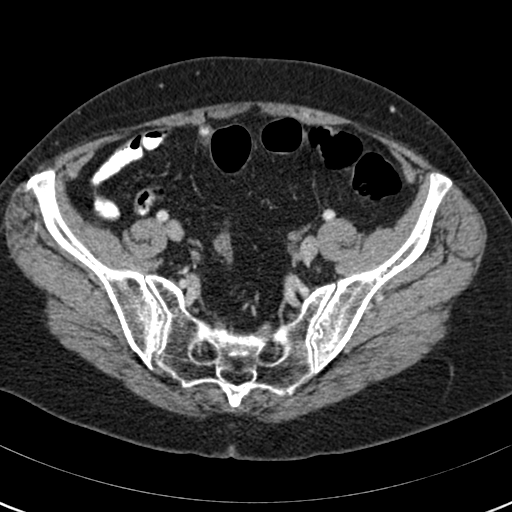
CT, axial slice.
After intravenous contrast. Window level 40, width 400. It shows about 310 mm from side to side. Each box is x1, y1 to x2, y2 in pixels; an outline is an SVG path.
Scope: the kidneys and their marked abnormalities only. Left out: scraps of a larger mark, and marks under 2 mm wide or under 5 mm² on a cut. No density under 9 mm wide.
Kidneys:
This slice is roughly 12 cm below the level of the kidneys and shows no kidney.